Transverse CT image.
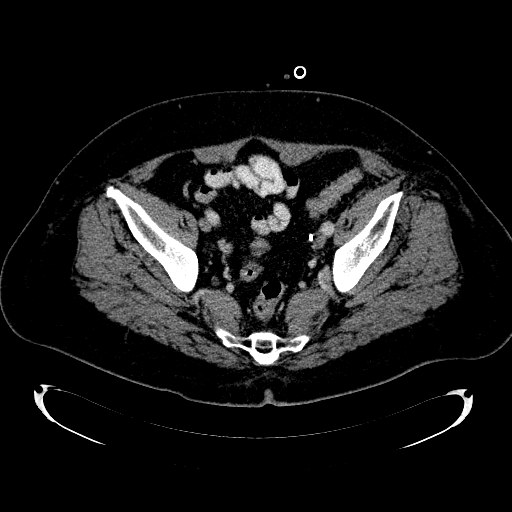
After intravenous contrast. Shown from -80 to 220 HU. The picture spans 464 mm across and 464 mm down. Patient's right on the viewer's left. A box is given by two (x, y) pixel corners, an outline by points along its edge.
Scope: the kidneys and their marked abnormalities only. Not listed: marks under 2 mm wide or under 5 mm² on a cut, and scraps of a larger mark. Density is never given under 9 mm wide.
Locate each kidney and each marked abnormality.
No kidney is on this slice, which lies roughly 13 cm below the level of the kidneys.